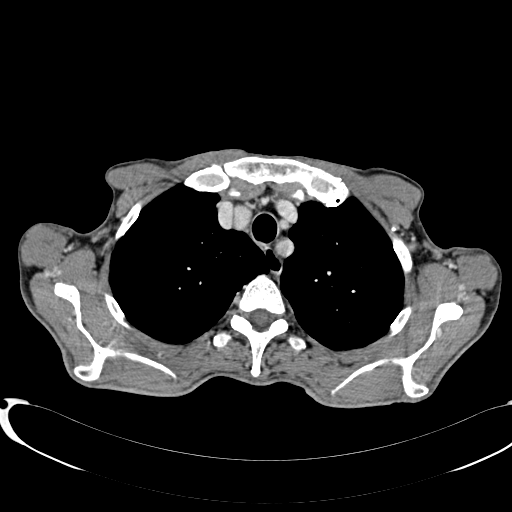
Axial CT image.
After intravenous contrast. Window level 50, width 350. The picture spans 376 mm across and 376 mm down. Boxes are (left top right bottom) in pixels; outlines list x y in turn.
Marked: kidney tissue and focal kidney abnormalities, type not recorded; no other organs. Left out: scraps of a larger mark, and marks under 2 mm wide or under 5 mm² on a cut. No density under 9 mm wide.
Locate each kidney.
The slice lies above the level of the kidneys, by about 22 cm; no kidney tissue is cut.
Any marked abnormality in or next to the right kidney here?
No.
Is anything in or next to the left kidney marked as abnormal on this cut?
No.